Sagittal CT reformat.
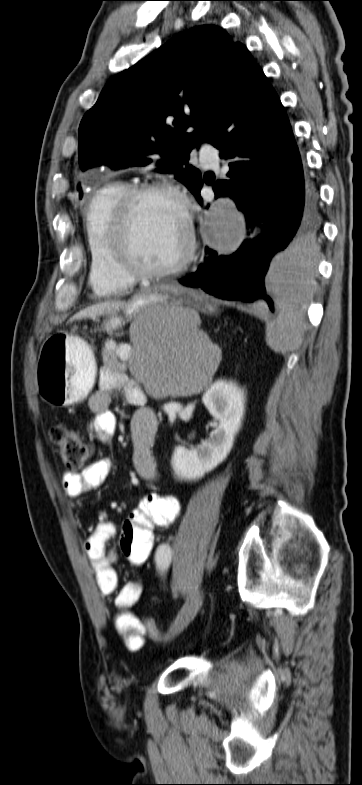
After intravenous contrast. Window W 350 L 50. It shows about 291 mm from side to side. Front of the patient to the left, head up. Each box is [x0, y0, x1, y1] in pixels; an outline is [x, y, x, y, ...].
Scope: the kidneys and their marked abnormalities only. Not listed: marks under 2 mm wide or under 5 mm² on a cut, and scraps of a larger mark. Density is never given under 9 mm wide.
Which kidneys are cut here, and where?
The left renal parenchyma is at [169, 377, 247, 483].
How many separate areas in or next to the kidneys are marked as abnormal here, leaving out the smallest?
None.
The left kidney shows no marked lesion here.